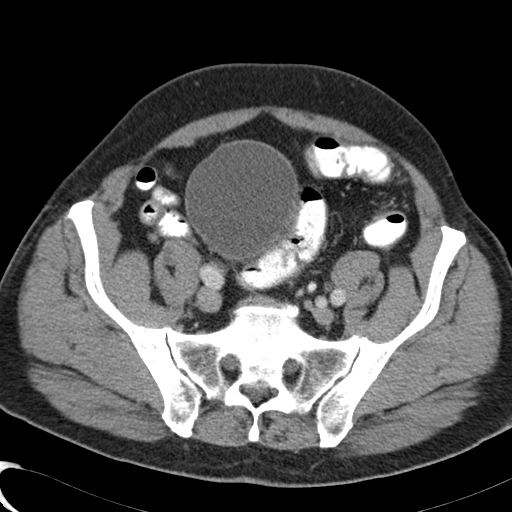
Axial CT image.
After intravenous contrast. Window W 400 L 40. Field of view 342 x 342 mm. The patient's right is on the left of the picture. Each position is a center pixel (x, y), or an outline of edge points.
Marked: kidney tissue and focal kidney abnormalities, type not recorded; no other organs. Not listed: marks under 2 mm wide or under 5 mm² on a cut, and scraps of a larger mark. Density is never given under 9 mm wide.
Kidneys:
No kidney is on this slice, which lies roughly 7 cm below the level of the kidneys.